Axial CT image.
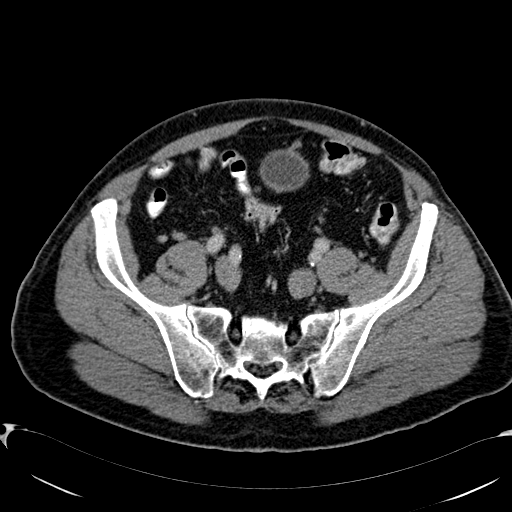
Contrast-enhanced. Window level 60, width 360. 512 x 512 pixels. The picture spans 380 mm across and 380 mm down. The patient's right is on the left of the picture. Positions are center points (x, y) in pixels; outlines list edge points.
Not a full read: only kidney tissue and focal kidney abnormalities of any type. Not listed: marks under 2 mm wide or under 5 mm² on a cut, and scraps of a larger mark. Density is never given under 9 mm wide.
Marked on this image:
The slice lies below the level of the kidney, by about 10 cm; no kidney tissue is cut.